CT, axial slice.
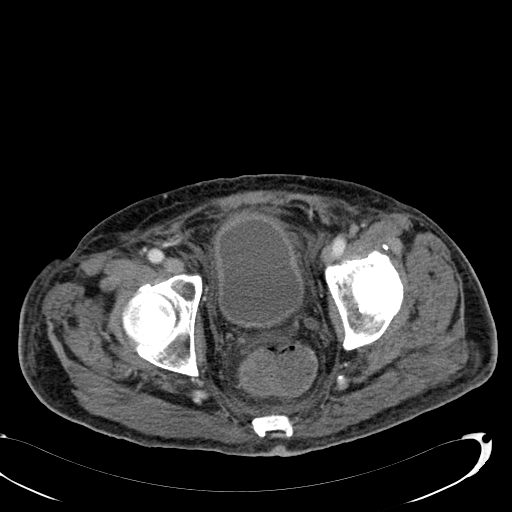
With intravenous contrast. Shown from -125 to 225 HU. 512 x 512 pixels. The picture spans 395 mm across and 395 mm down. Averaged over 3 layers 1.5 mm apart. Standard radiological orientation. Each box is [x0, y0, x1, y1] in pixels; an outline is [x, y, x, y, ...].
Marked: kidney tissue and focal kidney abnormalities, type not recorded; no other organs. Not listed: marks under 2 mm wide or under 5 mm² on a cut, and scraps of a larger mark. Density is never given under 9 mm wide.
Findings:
This slice is roughly 11 cm below the level of the kidneys and shows no kidney.